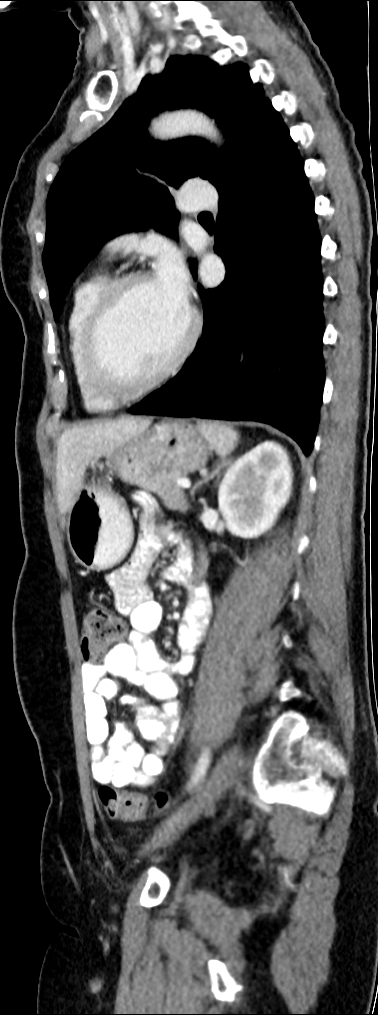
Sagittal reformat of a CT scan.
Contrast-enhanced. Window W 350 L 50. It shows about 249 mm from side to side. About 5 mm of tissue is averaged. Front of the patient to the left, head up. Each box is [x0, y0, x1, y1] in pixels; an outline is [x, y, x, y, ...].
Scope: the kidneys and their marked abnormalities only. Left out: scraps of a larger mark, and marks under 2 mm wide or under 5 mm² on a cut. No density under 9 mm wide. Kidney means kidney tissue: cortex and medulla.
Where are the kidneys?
Left kidney tissue: outline [266, 441, 273, 441, 278, 443, 287, 452, 292, 471, 291, 493, 287, 502, 282, 507, 278, 516, 269, 528, 253, 537, 241, 538, 233, 535, 229, 531, 224, 521, 220, 510, 220, 505, 218, 502, 220, 487, 228, 470, 233, 464, 257, 445].
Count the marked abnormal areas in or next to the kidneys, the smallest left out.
None.
No focal abnormality is marked in the left kidney on this image.